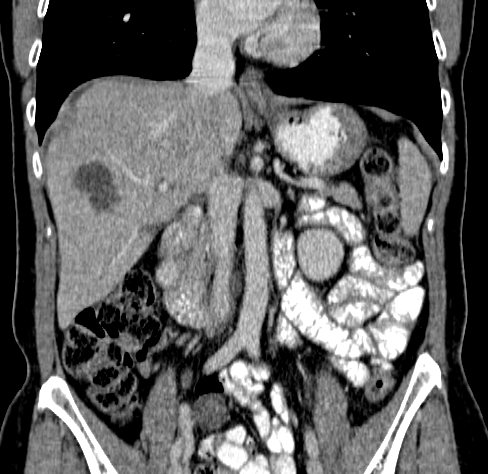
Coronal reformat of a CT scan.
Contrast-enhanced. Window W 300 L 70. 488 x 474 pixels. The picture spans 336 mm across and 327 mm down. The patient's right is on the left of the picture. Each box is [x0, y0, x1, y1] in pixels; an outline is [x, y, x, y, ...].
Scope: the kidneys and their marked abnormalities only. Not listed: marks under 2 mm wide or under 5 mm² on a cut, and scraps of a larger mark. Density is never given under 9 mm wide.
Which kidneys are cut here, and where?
Right kidney [154, 261, 179, 287]. Left kidney [296, 229, 344, 283].
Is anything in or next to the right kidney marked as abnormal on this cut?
No. No focal abnormality is marked in the right kidney on this image.
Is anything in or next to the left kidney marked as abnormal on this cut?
No. The left kidney shows no marked lesion here.